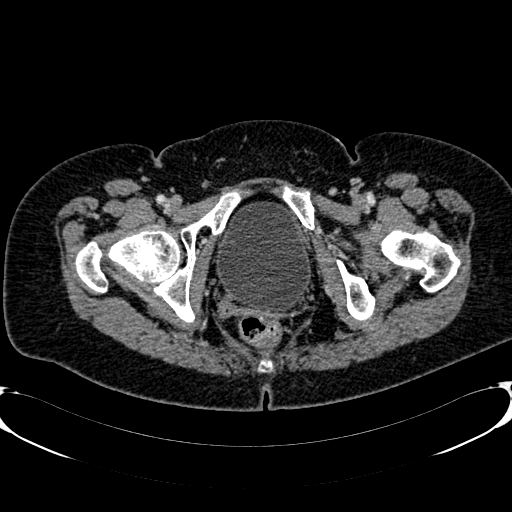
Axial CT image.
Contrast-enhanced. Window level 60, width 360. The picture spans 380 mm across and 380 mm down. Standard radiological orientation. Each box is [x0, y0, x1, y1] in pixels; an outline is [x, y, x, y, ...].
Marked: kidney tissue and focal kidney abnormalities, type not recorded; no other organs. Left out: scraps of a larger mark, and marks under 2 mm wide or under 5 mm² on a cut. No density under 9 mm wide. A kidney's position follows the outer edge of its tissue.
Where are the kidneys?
No kidney is on this slice, which lies roughly 17 cm below the level of the kidney.
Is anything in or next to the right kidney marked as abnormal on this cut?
No.
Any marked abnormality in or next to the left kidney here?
No.